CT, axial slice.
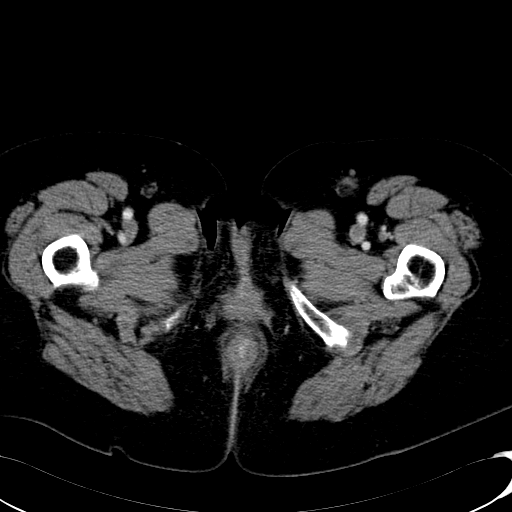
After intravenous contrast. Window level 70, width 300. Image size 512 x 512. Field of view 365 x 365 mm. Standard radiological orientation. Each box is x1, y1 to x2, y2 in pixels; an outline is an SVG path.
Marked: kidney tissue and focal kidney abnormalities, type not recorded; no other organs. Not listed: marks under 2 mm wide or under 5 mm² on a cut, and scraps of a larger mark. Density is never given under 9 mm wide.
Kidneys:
The slice lies below the level of the kidneys, by roughly 20 cm; no kidney tissue is cut.